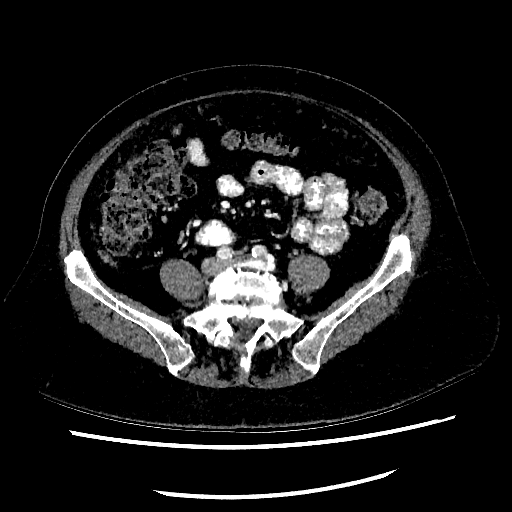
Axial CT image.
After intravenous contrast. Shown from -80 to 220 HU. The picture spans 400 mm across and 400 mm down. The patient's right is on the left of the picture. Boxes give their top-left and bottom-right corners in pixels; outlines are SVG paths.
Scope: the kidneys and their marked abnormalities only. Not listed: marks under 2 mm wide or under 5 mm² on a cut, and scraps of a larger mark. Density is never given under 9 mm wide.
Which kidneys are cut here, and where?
This slice is less than 3 cm below the level of the kidneys and shows no kidney.
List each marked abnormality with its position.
None.